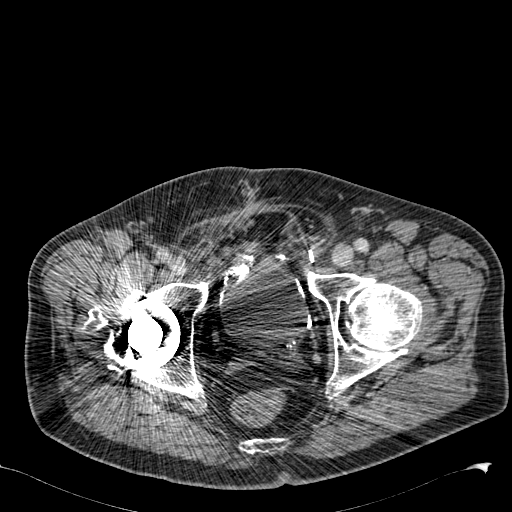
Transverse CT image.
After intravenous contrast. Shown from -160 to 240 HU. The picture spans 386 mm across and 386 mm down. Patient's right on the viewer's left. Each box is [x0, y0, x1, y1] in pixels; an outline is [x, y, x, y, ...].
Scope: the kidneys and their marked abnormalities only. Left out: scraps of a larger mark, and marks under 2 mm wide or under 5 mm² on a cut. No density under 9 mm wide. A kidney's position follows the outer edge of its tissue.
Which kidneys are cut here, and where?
The slice lies below the level of the kidney, by roughly 14 cm; no kidney tissue is cut.
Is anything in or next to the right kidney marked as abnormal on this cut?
No.
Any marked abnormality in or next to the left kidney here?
No.